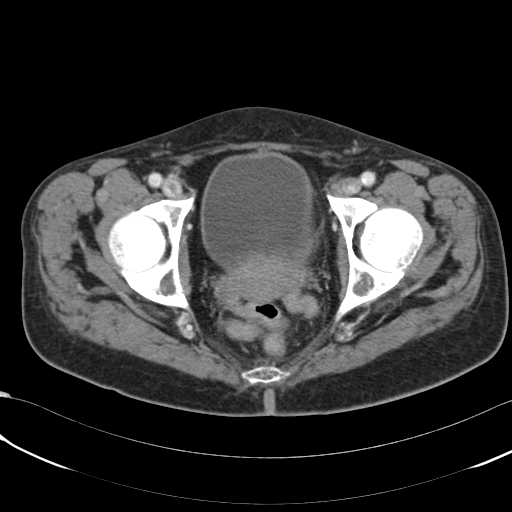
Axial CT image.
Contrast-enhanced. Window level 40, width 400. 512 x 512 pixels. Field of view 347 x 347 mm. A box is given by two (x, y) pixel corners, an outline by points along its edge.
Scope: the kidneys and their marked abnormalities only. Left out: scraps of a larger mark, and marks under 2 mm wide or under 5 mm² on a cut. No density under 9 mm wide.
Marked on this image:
This slice is about 13 cm below the level of the kidneys and shows no kidney.